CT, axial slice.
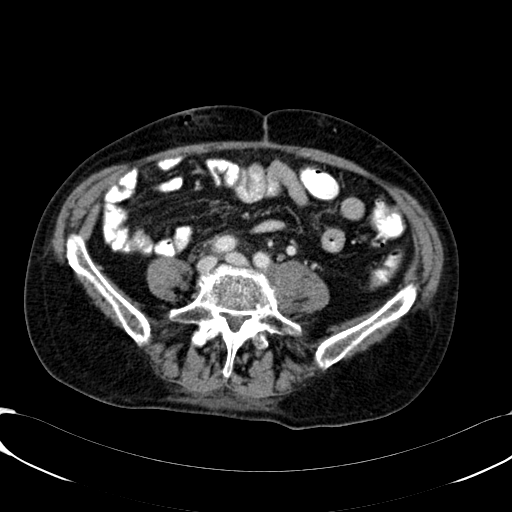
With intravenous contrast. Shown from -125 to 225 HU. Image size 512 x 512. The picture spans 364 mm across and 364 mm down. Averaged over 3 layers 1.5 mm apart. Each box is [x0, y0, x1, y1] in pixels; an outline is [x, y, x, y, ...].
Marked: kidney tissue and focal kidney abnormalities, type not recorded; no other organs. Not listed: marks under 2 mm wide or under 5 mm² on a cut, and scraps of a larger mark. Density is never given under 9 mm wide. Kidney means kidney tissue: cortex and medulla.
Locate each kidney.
No kidney is on this slice, which lies less than 3 cm below the level of the kidneys.
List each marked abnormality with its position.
None.